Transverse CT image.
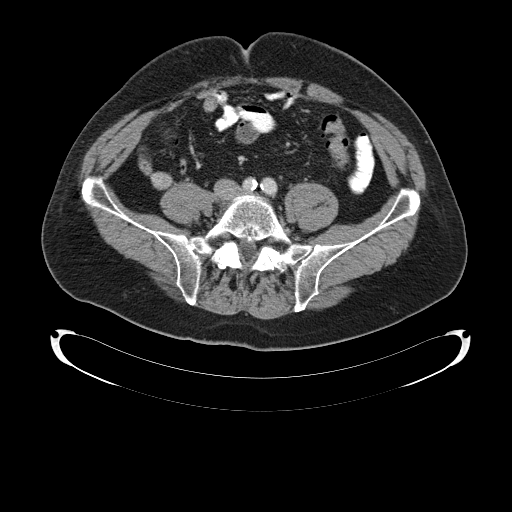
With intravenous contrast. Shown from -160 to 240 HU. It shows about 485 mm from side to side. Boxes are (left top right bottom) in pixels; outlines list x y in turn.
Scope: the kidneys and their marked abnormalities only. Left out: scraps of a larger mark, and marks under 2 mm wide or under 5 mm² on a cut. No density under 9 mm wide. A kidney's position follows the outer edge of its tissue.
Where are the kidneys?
This slice is about 4 cm below the level of the kidneys and shows no kidney.
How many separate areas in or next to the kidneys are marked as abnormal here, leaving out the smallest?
None.